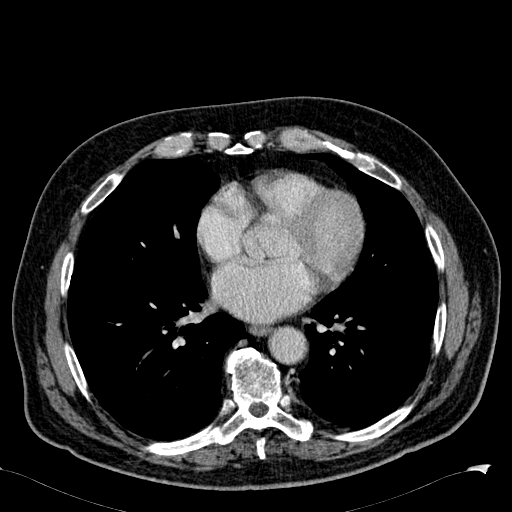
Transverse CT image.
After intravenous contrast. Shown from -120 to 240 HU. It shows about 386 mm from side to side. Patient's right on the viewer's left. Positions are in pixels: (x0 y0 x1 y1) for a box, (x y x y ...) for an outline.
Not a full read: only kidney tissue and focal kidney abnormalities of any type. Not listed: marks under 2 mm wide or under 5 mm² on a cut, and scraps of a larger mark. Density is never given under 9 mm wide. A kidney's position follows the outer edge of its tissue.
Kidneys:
The slice lies above the level of the kidney, by about 13 cm; no kidney tissue is cut.